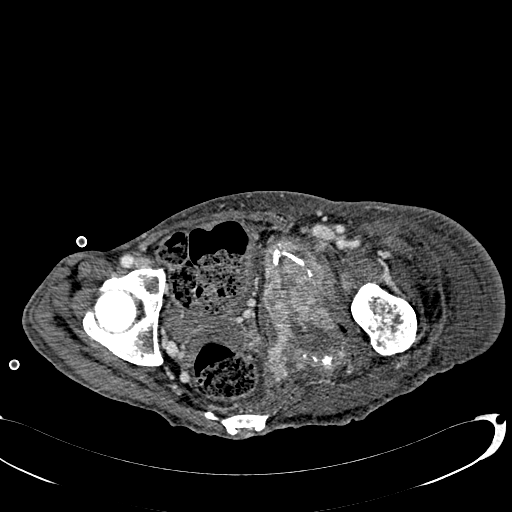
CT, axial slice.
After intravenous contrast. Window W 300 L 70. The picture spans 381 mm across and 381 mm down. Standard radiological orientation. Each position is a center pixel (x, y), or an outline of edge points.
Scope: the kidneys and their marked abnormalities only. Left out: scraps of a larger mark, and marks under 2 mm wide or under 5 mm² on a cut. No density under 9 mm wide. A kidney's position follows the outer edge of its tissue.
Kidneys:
This slice is about 11 cm below the level of the kidney and shows no kidney.